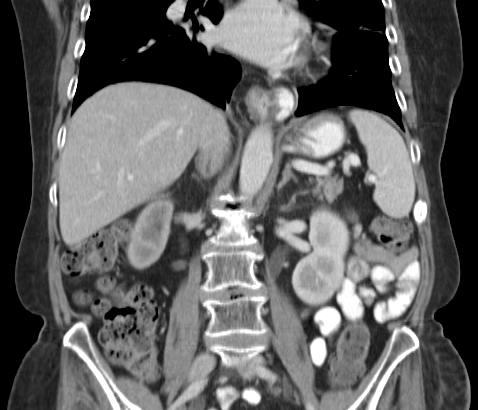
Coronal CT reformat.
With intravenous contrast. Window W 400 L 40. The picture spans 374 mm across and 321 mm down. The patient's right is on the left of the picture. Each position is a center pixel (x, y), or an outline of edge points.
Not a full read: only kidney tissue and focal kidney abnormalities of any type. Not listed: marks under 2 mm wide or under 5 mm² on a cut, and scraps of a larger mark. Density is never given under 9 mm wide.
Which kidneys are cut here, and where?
Right kidney tissue: outline (157, 197) (167, 197) (173, 204) (173, 215) (171, 217) (169, 235) (163, 252) (158, 260) (147, 268) (138, 269) (130, 263) (128, 258) (128, 247) (131, 230) (134, 222) (146, 205) (151, 200). Left kidney tissue: outline (319, 209) (330, 210) (345, 223) (349, 233) (349, 247) (344, 260) (344, 276) (337, 290) (332, 297) (321, 306) (312, 306) (303, 302) (296, 294) (292, 286) (292, 274) (298, 262) (303, 257) (310, 254) (313, 251) (313, 247) (309, 240) (310, 218) (314, 211).
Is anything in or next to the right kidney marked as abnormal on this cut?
No. The right kidney shows no marked lesion here.
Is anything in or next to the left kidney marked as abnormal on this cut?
No. No lesion is recorded in the left kidney on this cut.